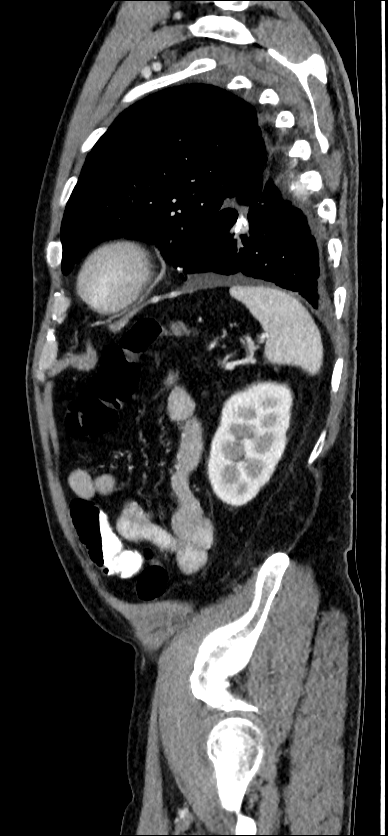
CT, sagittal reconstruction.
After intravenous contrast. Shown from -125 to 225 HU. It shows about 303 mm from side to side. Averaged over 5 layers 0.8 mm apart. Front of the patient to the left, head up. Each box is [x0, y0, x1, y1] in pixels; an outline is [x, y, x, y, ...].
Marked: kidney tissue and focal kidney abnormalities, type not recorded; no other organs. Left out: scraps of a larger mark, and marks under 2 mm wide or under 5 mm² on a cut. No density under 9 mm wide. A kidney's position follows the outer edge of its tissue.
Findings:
Left kidney tissue: [206, 381, 295, 509].